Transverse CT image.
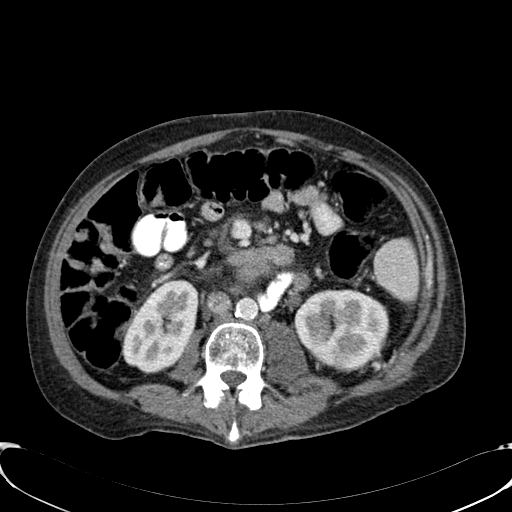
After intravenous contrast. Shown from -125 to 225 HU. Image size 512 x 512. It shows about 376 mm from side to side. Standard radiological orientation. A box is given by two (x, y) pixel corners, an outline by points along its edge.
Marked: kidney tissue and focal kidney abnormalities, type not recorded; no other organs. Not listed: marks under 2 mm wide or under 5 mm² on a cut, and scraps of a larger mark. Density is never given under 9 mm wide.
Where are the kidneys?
The right renal parenchyma is at (122, 279)-(200, 373). Left kidney tissue: (293, 288)-(389, 370), cut through its lower third.
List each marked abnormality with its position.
No focal abnormality is marked in either kidney on this image.